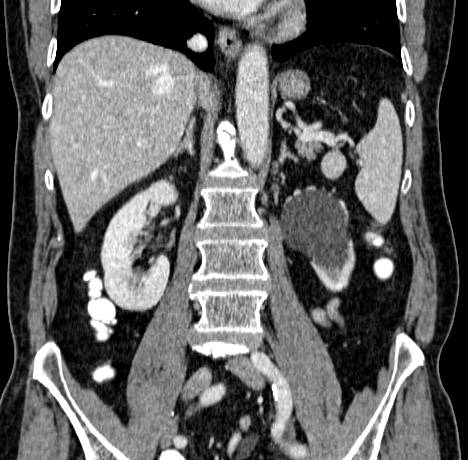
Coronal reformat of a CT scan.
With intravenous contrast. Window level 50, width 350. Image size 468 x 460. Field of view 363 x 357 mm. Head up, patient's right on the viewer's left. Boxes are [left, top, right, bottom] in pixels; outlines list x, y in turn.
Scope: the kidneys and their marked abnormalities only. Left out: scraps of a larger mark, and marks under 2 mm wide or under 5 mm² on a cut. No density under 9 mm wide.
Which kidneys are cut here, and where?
Right kidney tissue: outline [157, 182, 168, 182, 172, 184, 177, 190, 178, 197, 169, 205, 159, 205, 154, 201, 150, 201, 147, 204, 145, 226, 142, 231, 142, 234, 138, 237, 135, 243, 133, 251, 133, 275, 130, 279, 135, 281, 142, 280, 144, 275, 160, 255, 164, 255, 170, 263, 169, 277, 166, 287, 162, 293, 162, 296, 154, 306, 146, 311, 125, 310, 115, 304, 112, 297, 106, 290, 106, 274, 103, 268, 102, 259, 102, 250, 105, 236, 111, 222, 118, 211, 136, 195, 138, 195, 142, 190, 146, 190, 149, 186]. Left kidney tissue: outline [350, 243, 353, 245, 354, 251, 354, 265, 351, 274, 349, 276, 348, 284, 340, 292, 333, 292, 325, 287, 320, 278, 314, 271, 313, 267, 310, 265, 310, 261, 316, 261, 322, 267, 341, 267, 348, 260, 348, 249].
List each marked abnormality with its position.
No focal abnormality is recorded in either kidney on this cut.